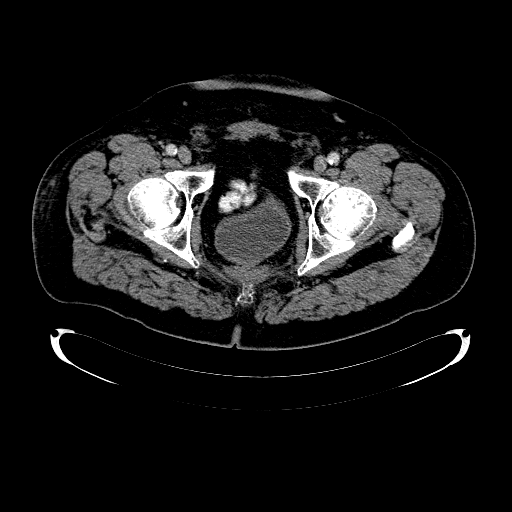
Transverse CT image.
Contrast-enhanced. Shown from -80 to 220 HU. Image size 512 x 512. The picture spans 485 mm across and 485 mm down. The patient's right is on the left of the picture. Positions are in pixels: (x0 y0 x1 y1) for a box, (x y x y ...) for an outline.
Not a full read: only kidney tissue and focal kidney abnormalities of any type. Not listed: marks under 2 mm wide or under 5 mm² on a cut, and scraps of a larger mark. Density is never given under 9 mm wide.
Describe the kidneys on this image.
The slice lies below the level of the kidneys, by about 16 cm; no kidney tissue is cut.